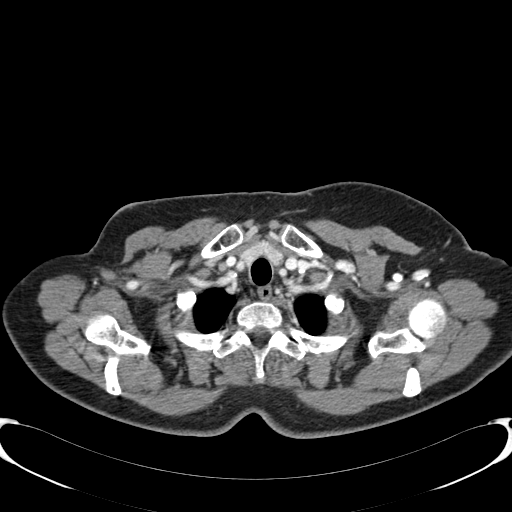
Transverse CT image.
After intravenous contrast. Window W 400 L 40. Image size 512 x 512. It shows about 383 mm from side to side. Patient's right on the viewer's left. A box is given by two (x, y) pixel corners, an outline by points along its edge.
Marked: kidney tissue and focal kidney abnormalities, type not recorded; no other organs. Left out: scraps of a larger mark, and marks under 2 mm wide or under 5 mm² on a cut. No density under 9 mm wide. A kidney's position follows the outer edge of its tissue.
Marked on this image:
No kidney is on this slice, which lies roughly 25 cm above the level of the kidneys.